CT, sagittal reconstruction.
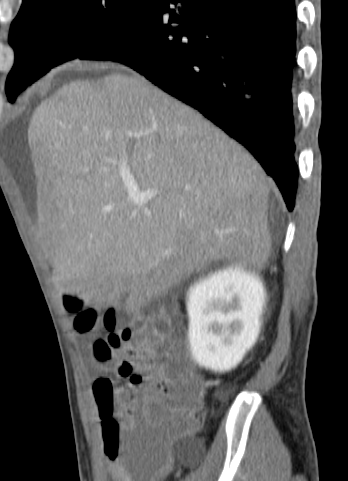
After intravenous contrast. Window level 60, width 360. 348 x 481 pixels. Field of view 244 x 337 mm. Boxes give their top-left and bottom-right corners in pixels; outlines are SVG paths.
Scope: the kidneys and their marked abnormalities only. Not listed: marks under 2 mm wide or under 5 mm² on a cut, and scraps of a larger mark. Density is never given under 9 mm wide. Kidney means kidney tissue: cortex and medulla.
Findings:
Right kidney tissue: outline M227 267H239L259 278L263 283L267 293L266 305L264 309L263 323L259 338L244 358L239 363L229 368L211 369L204 367L197 362L194 359L191 352L189 327L190 318L187 307V296L190 288L199 280Z.
No focal lesion is recorded in the right kidney on this cut.